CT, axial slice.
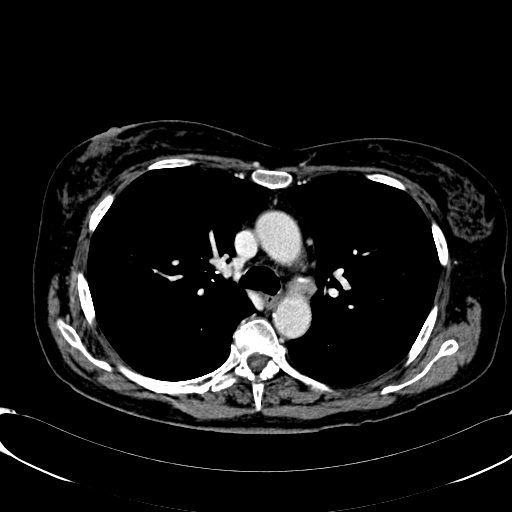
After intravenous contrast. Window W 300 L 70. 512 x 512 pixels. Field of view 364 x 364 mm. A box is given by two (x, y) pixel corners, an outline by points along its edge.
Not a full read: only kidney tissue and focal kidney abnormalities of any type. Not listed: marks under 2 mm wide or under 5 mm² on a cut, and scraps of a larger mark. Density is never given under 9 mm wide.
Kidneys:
This slice is about 19 cm above the level of the kidneys and shows no kidney.